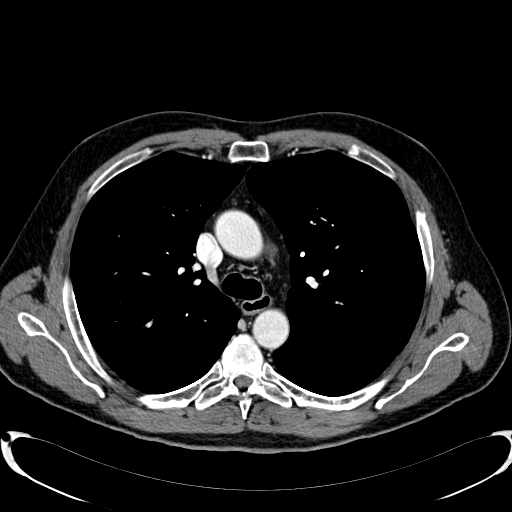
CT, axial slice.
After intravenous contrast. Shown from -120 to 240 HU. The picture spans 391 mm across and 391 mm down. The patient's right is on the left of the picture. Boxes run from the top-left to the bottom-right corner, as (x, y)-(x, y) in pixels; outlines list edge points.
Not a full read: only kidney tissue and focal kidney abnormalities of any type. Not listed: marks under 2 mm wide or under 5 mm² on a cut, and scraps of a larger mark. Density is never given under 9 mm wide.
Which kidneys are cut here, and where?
This slice is roughly 21 cm above the level of the kidney and shows no kidney.
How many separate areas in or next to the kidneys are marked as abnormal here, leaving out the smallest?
None.